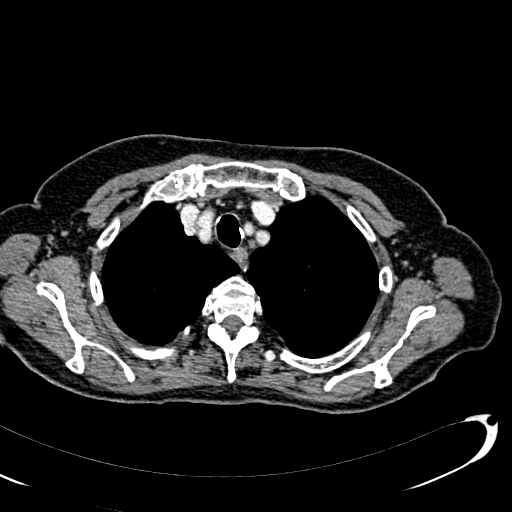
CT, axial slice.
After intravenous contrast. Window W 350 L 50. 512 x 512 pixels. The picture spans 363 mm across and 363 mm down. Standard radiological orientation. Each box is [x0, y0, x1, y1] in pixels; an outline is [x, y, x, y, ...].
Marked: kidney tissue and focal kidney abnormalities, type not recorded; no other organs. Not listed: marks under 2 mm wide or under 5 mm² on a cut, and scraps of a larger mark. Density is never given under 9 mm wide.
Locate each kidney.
The slice lies above the level of the kidneys, by about 23 cm; no kidney tissue is cut.
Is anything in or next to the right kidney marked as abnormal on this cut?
No.
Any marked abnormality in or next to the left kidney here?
No.